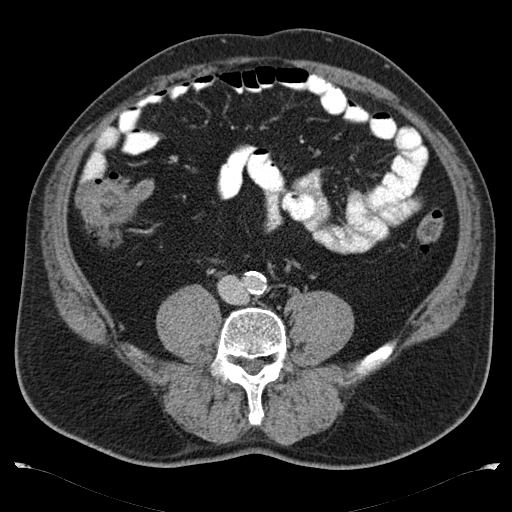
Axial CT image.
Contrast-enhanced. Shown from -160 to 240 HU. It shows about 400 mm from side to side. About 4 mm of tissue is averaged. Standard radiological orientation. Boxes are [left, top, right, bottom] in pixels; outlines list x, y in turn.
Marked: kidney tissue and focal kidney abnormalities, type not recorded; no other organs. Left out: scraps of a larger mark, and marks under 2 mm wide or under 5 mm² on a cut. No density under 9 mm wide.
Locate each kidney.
This slice is roughly 3 cm below the level of the kidneys and shows no kidney.
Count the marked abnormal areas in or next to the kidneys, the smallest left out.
None.